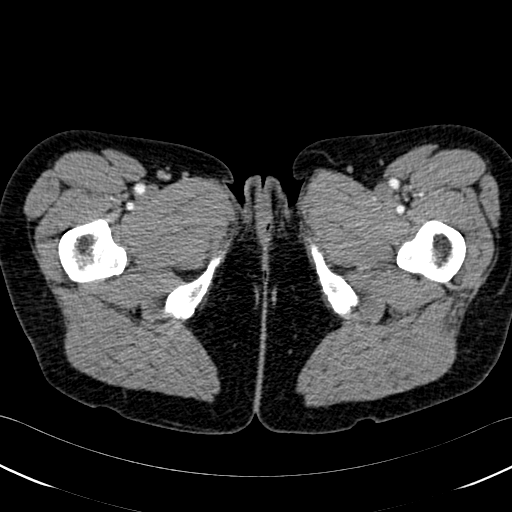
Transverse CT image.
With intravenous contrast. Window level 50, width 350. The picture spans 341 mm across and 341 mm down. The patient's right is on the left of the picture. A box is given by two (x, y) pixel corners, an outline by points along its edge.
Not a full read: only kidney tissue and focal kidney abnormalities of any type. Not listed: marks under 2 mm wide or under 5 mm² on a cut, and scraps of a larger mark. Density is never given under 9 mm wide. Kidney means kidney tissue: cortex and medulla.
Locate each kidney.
No kidney is on this slice, which lies about 24 cm below the level of the kidneys.
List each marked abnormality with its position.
None.